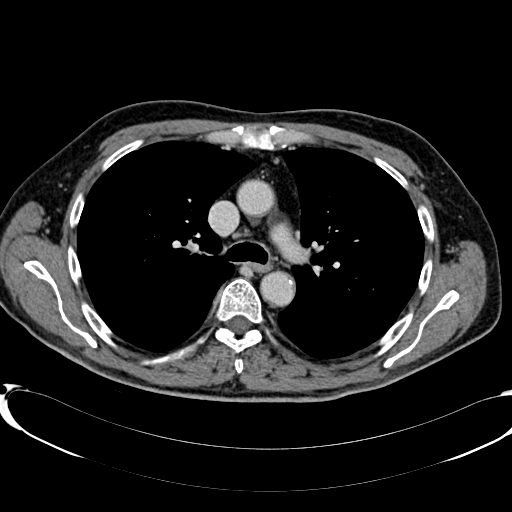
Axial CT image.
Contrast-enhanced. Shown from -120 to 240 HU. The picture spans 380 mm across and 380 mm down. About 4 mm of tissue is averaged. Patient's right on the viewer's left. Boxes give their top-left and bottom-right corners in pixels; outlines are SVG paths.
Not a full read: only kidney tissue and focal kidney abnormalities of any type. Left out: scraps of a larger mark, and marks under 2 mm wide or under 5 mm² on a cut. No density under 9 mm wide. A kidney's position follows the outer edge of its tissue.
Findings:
The slice lies above the level of the kidney, by roughly 22 cm; no kidney tissue is cut.